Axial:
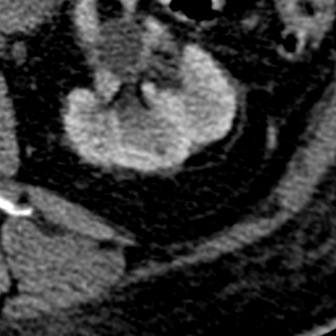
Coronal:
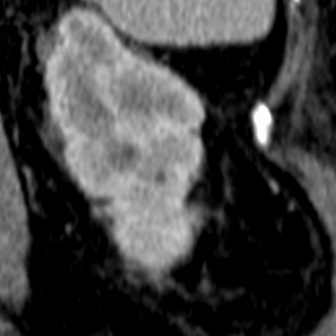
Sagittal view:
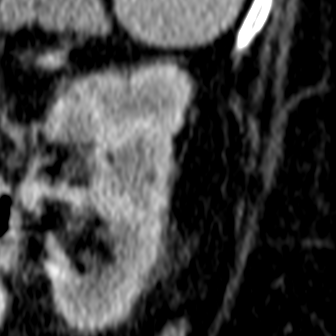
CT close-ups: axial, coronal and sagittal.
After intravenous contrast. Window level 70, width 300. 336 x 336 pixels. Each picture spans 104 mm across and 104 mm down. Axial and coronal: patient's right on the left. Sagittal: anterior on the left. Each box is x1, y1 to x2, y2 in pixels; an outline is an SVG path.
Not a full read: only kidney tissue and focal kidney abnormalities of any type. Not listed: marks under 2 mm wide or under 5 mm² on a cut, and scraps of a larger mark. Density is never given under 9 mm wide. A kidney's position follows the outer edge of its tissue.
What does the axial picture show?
Left kidney tissue: x1=59 y1=40 x2=242 y2=178; the slice crosses its middle third.
- The left kidney has an abnormality of 5 x 3 mm, posterior part, at x1=152 y1=141 x2=169 y2=160.
- 6 x 5 mm abnormality of the left kidney, lateral part, at x1=230 y1=81 x2=250 y2=101.
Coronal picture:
The left renal parenchyma is at x1=39 y1=3 x2=208 y2=282.
Abnormality of the left kidney, medial part, 6 x 5 mm, at x1=45 y1=122 x2=64 y2=145.
Left renal abnormality, at x1=154 y1=171 x2=167 y2=184; under 5 mm on this cut.
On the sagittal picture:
The left renal parenchyma is at x1=39 y1=57 x2=196 y2=335.
The left kidney has an abnormality of 5 x 4 mm, anterior part, at x1=54 y1=78 x2=74 y2=96.
Abnormality of the left kidney, at x1=142 y1=170 x2=159 y2=184; smaller than 5 mm in this plane.
Axial x1=152 y1=141 x2=169 y2=160, coronal x1=154 y1=171 x2=167 y2=184 and sagittal x1=142 y1=170 x2=159 y2=184 show the same abnormality: left kidney, posterior middle third, 4 x 5 x 3 mm (transverse x AP x craniocaudal).